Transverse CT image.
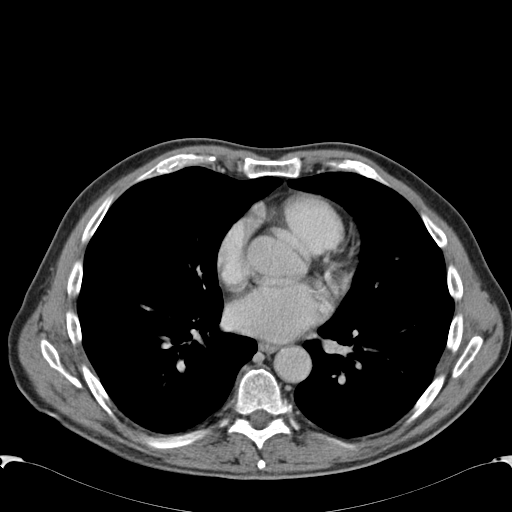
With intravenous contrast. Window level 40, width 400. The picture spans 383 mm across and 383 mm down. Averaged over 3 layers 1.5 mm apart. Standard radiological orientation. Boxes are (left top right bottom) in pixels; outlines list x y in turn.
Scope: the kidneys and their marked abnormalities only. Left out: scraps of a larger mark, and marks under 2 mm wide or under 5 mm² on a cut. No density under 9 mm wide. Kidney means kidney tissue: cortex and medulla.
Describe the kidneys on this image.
The slice lies above the level of the kidneys, by about 10 cm; no kidney tissue is cut.